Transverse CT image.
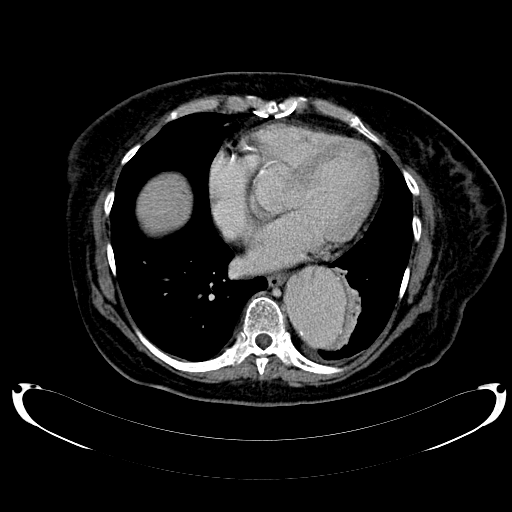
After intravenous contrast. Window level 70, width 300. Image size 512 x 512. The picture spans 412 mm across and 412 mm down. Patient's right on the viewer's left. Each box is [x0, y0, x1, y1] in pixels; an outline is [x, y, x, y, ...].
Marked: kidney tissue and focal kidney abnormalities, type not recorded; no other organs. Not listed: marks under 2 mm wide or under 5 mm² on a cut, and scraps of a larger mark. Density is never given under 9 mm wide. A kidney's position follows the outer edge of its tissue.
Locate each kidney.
This slice is roughly 9 cm above the level of the kidneys and shows no kidney.
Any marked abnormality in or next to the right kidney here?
No.
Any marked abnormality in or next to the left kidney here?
No.